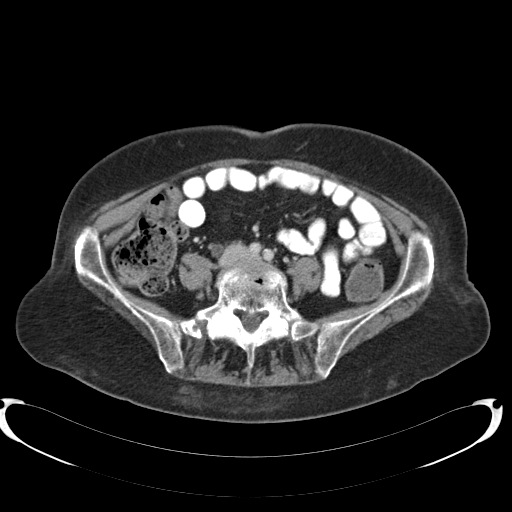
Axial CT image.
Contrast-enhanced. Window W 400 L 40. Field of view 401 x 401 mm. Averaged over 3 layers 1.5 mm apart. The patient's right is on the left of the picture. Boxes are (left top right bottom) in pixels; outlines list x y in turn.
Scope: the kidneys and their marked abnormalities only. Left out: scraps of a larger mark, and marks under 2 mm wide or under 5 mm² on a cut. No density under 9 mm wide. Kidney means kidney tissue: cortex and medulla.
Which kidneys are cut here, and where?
The slice lies below the level of the kidneys, by roughly 3 cm; no kidney tissue is cut.
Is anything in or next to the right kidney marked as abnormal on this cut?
No.
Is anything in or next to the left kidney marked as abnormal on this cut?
No.